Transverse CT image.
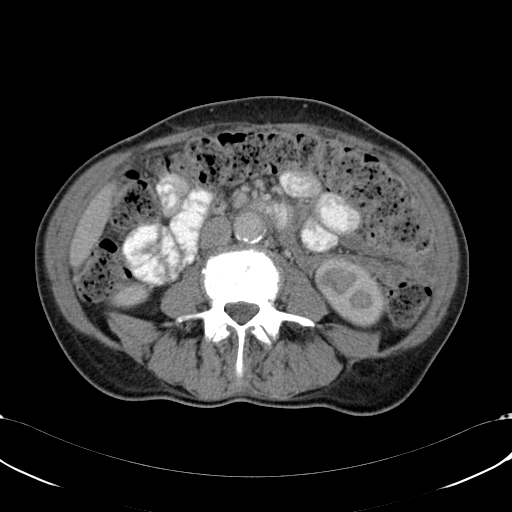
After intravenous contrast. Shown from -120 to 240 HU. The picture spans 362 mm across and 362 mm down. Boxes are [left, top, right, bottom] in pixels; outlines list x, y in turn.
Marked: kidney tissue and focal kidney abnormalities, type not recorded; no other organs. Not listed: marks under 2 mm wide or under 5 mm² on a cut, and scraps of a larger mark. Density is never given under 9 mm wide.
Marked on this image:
Right kidney tissue: outline [132, 283, 145, 285, 149, 290, 149, 298, 144, 303, 141, 303, 132, 307, 119, 308, 116, 306, 112, 306, 110, 302, 111, 295, 121, 287], cut through its lower pole. Left kidney tissue: outline [330, 262, 350, 262, 347, 263, 354, 264, 354, 266, 364, 271, 378, 285, 382, 293, 382, 305, 380, 316, 374, 323, 370, 325, 359, 325, 347, 320, 337, 312, 333, 306, 327, 301, 319, 287, 317, 289, 316, 270, 321, 265]; the slice crosses its lower pole.
No focal abnormality is marked in the right kidney on this image.